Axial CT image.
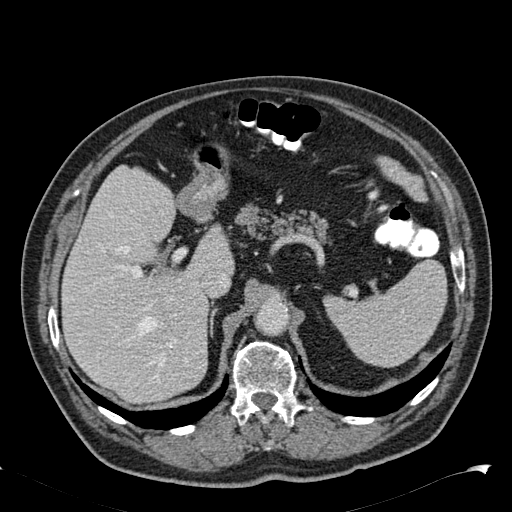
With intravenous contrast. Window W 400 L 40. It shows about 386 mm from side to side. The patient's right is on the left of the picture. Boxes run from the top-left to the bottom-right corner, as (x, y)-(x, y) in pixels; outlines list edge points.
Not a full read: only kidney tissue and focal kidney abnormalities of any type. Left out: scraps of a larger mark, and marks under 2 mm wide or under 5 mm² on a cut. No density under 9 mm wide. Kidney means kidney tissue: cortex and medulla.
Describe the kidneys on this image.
This slice is less than 3 cm above the level of the kidney and shows no kidney.